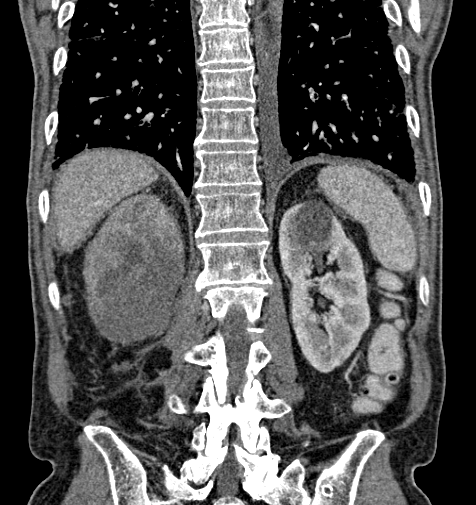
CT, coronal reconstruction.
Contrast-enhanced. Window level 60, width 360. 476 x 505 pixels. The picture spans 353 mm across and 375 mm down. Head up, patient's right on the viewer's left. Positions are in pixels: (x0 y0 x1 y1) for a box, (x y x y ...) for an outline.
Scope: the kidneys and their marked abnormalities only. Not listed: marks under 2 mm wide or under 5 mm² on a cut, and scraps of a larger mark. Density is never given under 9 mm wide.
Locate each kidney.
Right kidney tissue: in two parts, outline (135 196 149 196 162 202 160 207 175 220 180 237 183 242 182 247 185 252 185 256 172 254 169 252 159 252 146 256 144 251 155 249 158 247 152 244 128 244 121 246 119 248 122 251 121 254 127 258 126 260 100 265 98 267 98 282 95 289 95 295 102 310 102 314 98 320 95 317 94 310 89 304 90 292 87 288 87 281 83 277 86 261 85 254 90 248 91 243 97 236 105 222 111 216 116 208 129 198) and outline (150 331 158 331 158 333 152 336 145 337 141 340 135 340 130 342 115 342 113 340 108 339 108 336 116 338 126 338 132 335 146 334). Left kidney tissue: outline (298 204 302 205 295 218 295 228 291 232 295 236 295 238 301 244 304 245 308 245 313 241 327 239 328 236 333 232 330 211 331 210 335 213 337 219 352 244 356 248 356 251 362 260 362 268 365 274 367 284 367 301 369 303 371 313 371 322 359 341 358 346 354 352 342 365 340 365 328 374 320 373 309 364 301 351 292 321 292 285 285 276 282 266 279 242 279 229 281 220 283 214 287 210).
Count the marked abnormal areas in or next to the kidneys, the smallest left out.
Two.
- Lesion of the right kidney, 82 by 66 mm, outline (169 251 173 254 184 256 184 265 177 277 181 281 173 303 175 313 169 323 159 331 152 331 147 334 133 335 127 338 111 337 99 329 100 325 98 320 102 313 102 311 95 296 95 288 98 281 98 266 120 260 138 260 144 256 148 256 158 252); about 30 HU inside, lower than the kidney tissue beside it (about 55 HU).
- Lesion of the left kidney, upper pole, 35 by 30 mm, at (290 199 334 246); average density 10 HU, darker than the nearby kidney tissue (about 90 HU).